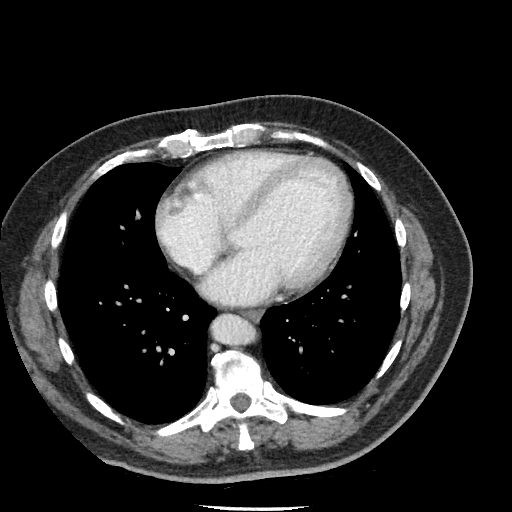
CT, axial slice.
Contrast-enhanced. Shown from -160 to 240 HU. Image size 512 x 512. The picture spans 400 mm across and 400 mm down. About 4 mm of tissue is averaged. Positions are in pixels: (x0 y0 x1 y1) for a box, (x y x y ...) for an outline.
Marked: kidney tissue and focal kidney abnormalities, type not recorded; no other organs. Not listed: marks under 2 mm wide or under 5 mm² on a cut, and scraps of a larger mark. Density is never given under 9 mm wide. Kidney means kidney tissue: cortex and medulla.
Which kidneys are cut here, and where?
The slice lies above the level of the kidney, by roughly 6 cm; no kidney tissue is cut.
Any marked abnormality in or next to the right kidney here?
No.
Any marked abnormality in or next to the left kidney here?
No.